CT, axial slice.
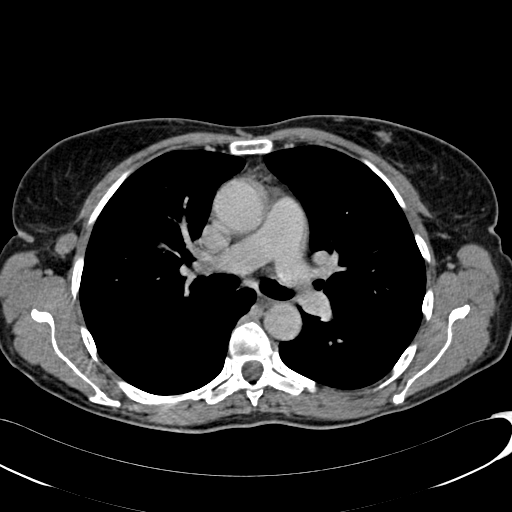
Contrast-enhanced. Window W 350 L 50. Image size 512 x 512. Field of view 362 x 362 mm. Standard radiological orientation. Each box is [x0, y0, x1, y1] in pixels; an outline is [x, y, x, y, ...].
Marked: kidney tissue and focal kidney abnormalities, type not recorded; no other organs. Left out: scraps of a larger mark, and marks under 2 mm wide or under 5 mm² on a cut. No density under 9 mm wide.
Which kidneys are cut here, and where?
This slice is roughly 12 cm above the level of the kidneys and shows no kidney.
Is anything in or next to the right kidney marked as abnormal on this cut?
No.
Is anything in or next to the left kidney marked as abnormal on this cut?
No.